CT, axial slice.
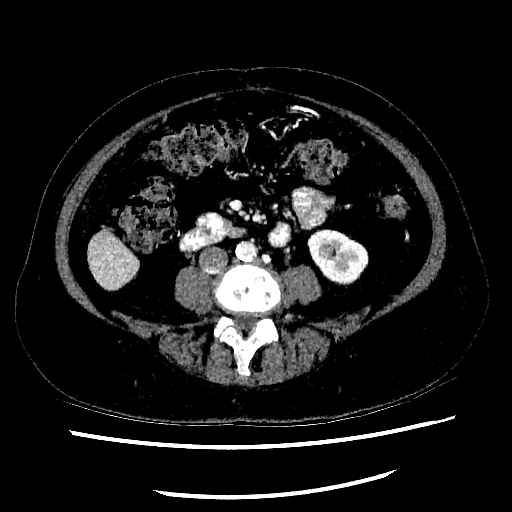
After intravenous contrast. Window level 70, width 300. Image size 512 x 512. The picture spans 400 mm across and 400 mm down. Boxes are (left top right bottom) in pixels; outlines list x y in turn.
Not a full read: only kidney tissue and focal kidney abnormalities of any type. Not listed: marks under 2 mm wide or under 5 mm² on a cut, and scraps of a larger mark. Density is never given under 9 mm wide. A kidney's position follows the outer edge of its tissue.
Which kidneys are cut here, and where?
No right kidney on this image. Left kidney tissue: (307 228 371 286), at the level of its lower pole.
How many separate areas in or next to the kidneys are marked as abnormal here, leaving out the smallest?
None.
The left kidney shows no marked focal abnormality here.